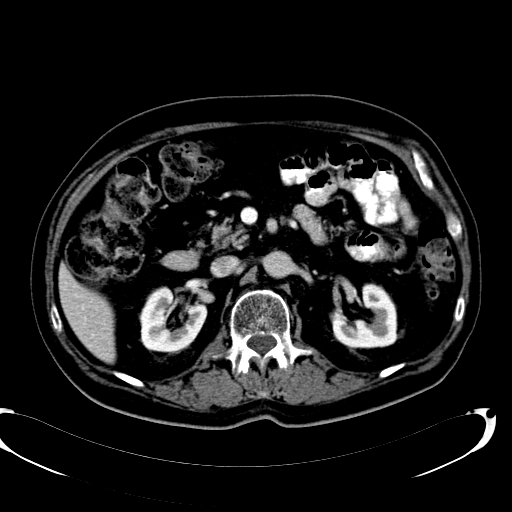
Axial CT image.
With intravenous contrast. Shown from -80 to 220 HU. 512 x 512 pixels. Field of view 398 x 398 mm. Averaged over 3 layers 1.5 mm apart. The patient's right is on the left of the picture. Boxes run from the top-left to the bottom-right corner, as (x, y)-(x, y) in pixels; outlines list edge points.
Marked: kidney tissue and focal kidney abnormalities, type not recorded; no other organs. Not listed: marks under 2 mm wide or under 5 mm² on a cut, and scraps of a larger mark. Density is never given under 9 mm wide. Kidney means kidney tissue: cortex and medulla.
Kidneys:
Right kidney tissue: (138, 285)-(209, 354). The left renal parenchyma is at (329, 281)-(400, 350); the slice crosses its interpolar region.
No abnormality is recorded in either kidney on this cut.